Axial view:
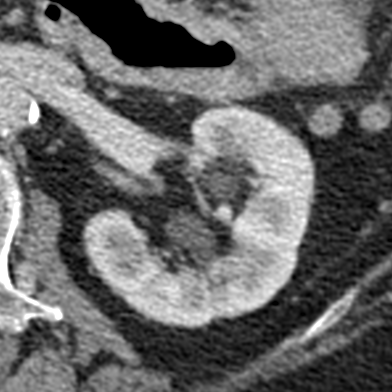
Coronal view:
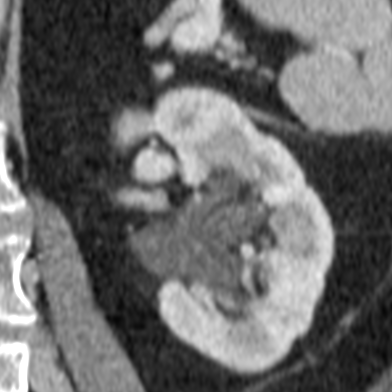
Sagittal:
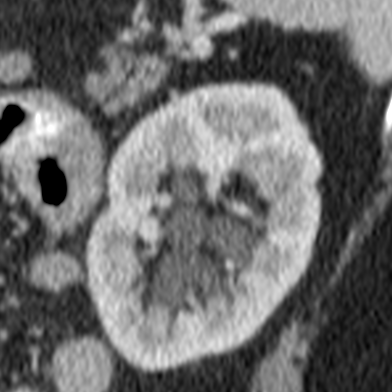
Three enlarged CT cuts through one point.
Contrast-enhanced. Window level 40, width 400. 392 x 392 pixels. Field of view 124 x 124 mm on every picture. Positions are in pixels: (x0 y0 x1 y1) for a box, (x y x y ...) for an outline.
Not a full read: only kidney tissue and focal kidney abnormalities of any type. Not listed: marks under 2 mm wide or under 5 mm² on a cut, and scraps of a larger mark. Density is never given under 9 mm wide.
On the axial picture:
Left kidney tissue: outline (215 107 248 107 254 113 267 115 278 123 283 123 303 143 311 159 311 169 316 172 316 196 311 199 311 215 308 218 308 228 300 242 300 249 295 252 295 265 290 273 287 284 281 287 279 292 271 300 257 306 254 311 246 311 239 316 226 316 222 319 212 319 203 327 178 327 167 321 145 316 122 295 113 292 105 279 95 269 89 255 89 250 84 247 84 229 89 227 89 222 98 213 105 213 108 208 120 208 123 213 139 224 147 243 155 248 158 259 164 268 172 271 177 271 179 269 203 269 214 261 222 260 234 248 234 222 245 203 249 202 255 193 255 188 253 186 255 170 243 158 195 157 196 150 192 138 192 124 206 113 212 112), at the level of its middle third.
- Marked area at the sinus of the left kidney, outline (176 201 192 214 195 222 213 238 216 244 216 256 210 263 198 263 190 253 188 253 169 234 166 234 163 231 163 228 158 221 158 216 163 208 172 205); like every area marked in the sinus, possibly part of the collecting system rather than a lesion; mean about 0 HU, hypodense to the adjacent parenchyma (80 HU).
- Area marked in the left renal sinus, at (196 169 239 206); mean about 10 HU, close to water in density, hypodense to the adjacent parenchyma (80 HU).
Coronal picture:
Left kidney tissue: outline (190 87 207 87 216 92 225 93 240 103 250 114 260 130 269 132 290 152 294 160 301 167 308 185 316 190 325 211 332 218 335 232 335 252 332 266 327 271 324 290 316 314 304 336 293 343 287 355 273 367 255 376 245 376 232 369 222 367 178 339 168 323 162 318 158 296 162 283 172 277 188 284 197 291 205 293 216 306 232 319 238 319 250 312 265 296 269 286 271 251 275 243 275 236 271 228 270 210 260 204 252 188 232 174 217 172 211 174 202 182 186 182 182 176 177 153 168 141 158 135 134 141 128 145 121 144 115 135 116 123 125 113 151 112 163 95 175 89).
Marked area at the sinus of the left kidney, outline (190 202 216 202 223 207 249 208 243 213 251 218 251 224 240 228 250 230 259 238 254 240 235 240 228 245 220 247 227 253 237 258 251 261 242 269 231 270 229 272 230 279 234 286 230 287 224 293 202 291 207 285 195 278 182 278 167 269 153 268 142 261 139 243 136 240 124 237 145 234 151 227 172 219 159 213 180 211 186 203).
Marked area at the sinus of the left kidney, at (194 176 243 199).
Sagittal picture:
Left kidney tissue: (82 78 324 375).
Area marked in the left renal sinus, outline (182 206 195 206 203 216 233 217 248 226 255 235 264 238 254 240 251 243 252 248 241 254 224 253 215 250 204 242 195 246 193 248 199 258 213 261 211 265 211 276 215 290 212 292 189 292 181 297 159 297 155 294 156 270 166 266 170 260 171 250 186 247 185 246 169 243 173 238 163 227 175 223 171 220 170 214 164 208).
Area marked in the left renal sinus, at (170 176 211 199).
Axial (196 169 239 206), coronal (194 176 243 199) and sagittal (170 176 211 199) show the same marked area: left renal sinus.